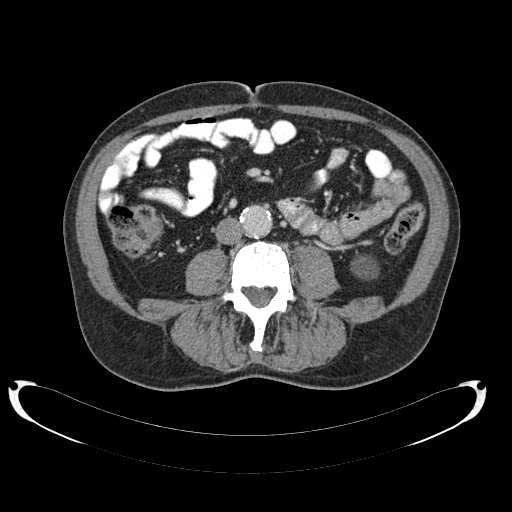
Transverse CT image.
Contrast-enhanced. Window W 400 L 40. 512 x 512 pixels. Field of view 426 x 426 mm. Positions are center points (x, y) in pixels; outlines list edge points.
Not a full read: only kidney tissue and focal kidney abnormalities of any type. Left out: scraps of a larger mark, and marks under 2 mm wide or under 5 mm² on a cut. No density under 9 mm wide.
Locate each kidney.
The right kidney is not seen on this cut. On the left, this cut meets only the abnormality; it joins the kidney tissue on other slices.
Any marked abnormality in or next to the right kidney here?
No.
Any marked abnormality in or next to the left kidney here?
Yes. Abnormality of the left kidney, 26 x 23 mm, at center (365, 267); about 0 HU inside.